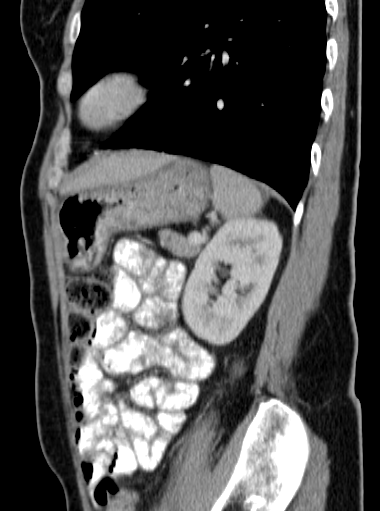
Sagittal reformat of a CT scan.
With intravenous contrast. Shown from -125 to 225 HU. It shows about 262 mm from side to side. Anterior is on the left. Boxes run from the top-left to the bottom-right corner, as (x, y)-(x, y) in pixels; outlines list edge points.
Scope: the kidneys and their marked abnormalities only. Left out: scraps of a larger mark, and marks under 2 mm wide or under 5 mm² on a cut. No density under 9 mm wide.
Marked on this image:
The left renal parenchyma is at (181, 217)-(284, 347).
The left kidney shows no marked lesion here.